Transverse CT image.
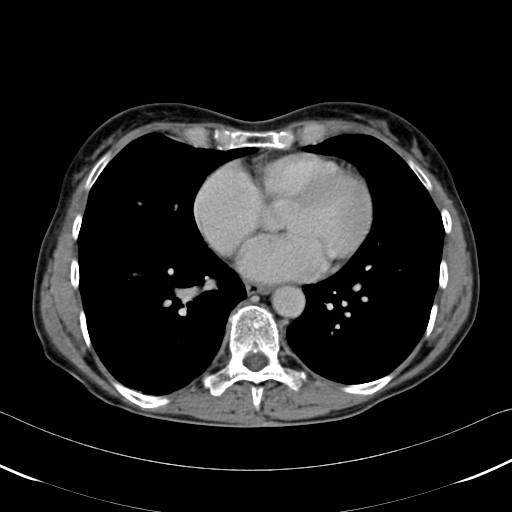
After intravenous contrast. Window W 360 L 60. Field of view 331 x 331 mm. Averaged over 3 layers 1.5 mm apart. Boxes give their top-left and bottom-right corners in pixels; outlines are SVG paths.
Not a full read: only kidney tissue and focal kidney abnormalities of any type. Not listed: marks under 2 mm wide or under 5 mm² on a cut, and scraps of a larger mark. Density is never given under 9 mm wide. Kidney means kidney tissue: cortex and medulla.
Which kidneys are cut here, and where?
The slice lies above the level of the kidneys, by about 9 cm; no kidney tissue is cut.
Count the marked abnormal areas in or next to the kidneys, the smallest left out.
None.